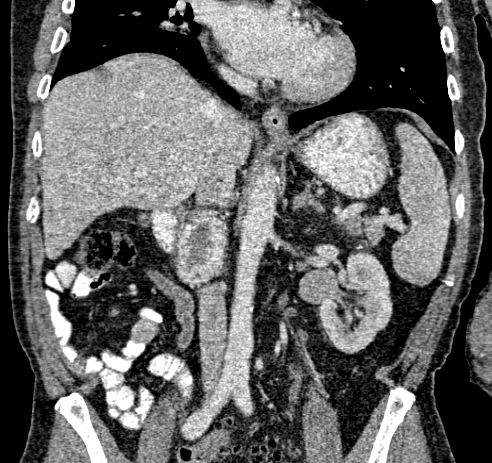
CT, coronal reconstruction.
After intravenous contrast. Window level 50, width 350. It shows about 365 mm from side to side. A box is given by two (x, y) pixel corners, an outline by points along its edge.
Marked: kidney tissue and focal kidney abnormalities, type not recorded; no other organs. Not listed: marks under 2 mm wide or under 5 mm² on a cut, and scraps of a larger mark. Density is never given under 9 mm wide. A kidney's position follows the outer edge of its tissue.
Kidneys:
The right renal parenchyma is at (174, 207)-(230, 288); the outlined structure lies near the midline and may not be kidney. The left renal parenchyma is at (318, 251)-(394, 357).
No focal abnormality is marked in either kidney on this image.